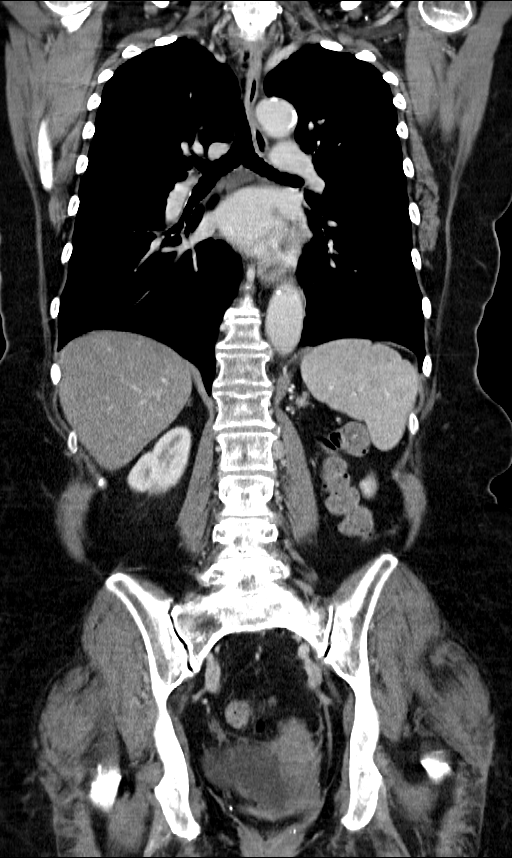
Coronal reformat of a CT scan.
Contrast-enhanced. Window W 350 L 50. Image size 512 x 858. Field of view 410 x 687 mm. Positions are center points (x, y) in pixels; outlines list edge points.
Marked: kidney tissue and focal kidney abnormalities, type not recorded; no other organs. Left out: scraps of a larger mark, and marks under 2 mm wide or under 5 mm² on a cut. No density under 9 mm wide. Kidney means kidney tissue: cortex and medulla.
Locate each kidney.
Right kidney tissue: outline (178, 426) (184, 426) (189, 431) (189, 448) (185, 464) (177, 478) (177, 481) (166, 492) (153, 492) (153, 489) (151, 487) (149, 489) (136, 489) (130, 485) (128, 482) (128, 476) (138, 459) (151, 451) (156, 444) (171, 429) (174, 429). No left kidney on this image.
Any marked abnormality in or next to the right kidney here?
No. No focal abnormality is marked in the right kidney on this image.
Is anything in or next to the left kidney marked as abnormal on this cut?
No.